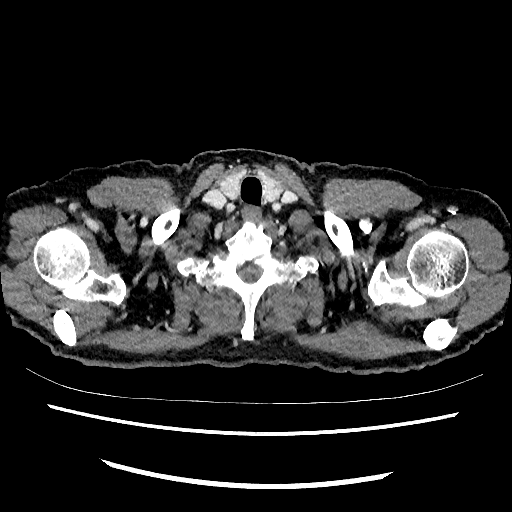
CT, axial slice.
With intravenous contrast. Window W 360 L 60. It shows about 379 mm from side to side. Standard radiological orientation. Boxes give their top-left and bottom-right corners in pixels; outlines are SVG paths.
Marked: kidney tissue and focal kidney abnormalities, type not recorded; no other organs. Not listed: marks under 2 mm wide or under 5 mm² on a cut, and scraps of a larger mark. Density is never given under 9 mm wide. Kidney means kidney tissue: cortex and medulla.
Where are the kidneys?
No kidney is on this slice, which lies about 29 cm above the level of the kidneys.
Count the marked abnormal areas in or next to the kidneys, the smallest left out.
None.